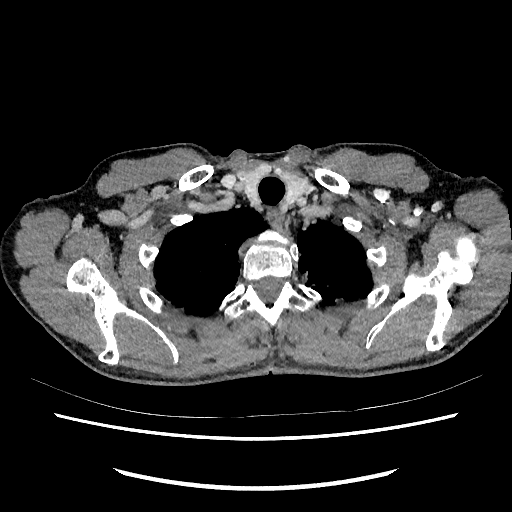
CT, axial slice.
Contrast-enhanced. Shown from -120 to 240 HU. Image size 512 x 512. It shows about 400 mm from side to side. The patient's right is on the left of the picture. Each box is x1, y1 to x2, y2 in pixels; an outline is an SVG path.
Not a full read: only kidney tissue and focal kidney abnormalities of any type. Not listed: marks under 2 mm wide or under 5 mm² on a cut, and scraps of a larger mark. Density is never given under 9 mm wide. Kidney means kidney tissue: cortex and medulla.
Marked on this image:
No kidney is on this slice, which lies roughly 26 cm above the level of the kidneys.